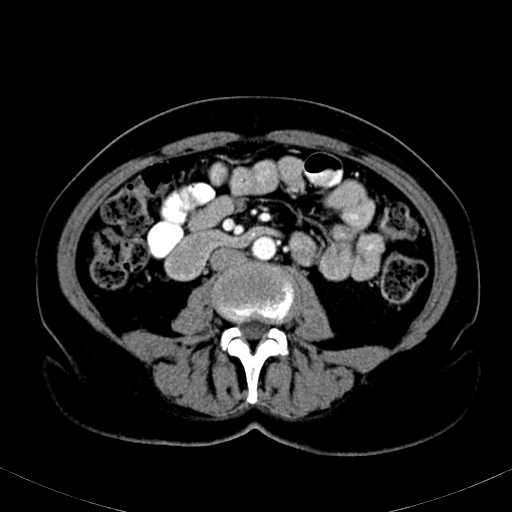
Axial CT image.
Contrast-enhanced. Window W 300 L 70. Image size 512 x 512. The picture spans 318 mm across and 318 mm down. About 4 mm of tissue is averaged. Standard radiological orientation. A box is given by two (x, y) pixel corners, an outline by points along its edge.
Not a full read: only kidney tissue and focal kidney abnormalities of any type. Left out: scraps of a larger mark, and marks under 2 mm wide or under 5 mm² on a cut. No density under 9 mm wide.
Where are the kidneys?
This slice is less than 3 cm below the level of the kidneys and shows no kidney.
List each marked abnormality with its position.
None.